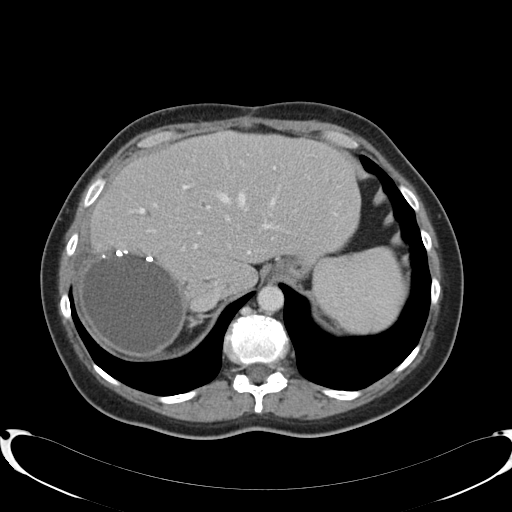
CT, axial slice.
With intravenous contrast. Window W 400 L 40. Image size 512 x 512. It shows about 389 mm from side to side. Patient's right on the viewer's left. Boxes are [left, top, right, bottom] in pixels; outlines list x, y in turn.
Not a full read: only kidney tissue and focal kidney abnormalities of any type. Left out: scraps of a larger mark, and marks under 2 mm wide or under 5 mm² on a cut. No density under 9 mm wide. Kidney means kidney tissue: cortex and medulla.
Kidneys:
The slice lies above the level of the kidneys, by less than 3 cm; no kidney tissue is cut.